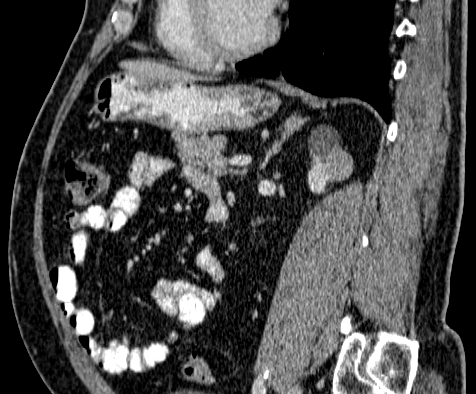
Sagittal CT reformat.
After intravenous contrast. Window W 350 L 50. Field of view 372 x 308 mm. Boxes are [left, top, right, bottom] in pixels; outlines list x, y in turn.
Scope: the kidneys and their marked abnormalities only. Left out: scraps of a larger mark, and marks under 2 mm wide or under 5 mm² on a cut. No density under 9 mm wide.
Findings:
Left kidney tissue: outline [316, 155, 322, 159, 327, 159, 328, 163, 325, 165, 326, 171, 330, 175, 329, 177, 332, 179, 325, 186, 325, 188, 322, 192, 314, 192, 308, 184, 308, 177, 311, 170, 312, 161].
The left kidney has a lesion of 48 mm, outline [318, 125, 329, 125, 338, 131, 340, 134, 341, 137, 339, 145, 334, 149, 332, 152, 336, 154, 339, 150, 344, 150, 352, 156, 353, 169, 348, 179, 332, 180, 328, 178, 329, 175, 325, 172, 326, 169, 324, 167, 327, 161, 325, 159, 320, 159, 312, 154, 306, 145, 312, 132]; mean about 35 HU, lower than the kidney tissue beside it (about 110 HU).